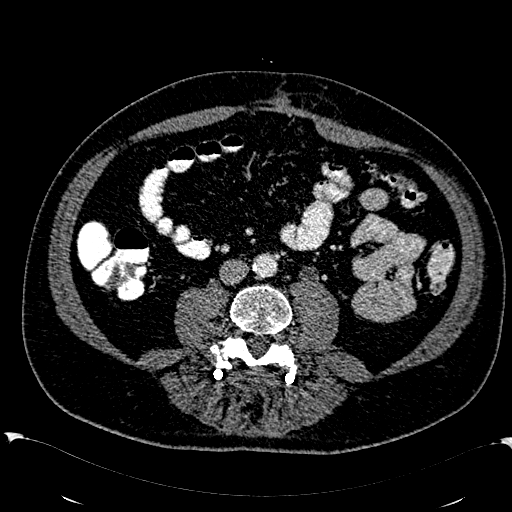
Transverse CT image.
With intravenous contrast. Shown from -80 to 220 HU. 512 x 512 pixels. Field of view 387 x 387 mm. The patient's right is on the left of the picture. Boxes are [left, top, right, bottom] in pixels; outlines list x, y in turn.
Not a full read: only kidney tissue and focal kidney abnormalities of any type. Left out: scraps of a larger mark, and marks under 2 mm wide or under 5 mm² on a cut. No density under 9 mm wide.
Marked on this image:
The slice lies below the level of the kidneys, by less than 3 cm; no kidney tissue is cut.